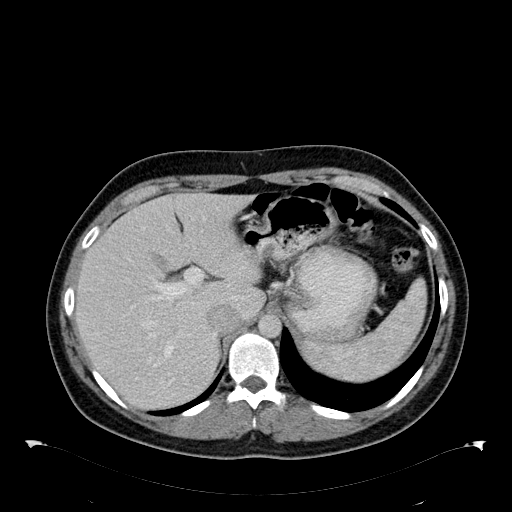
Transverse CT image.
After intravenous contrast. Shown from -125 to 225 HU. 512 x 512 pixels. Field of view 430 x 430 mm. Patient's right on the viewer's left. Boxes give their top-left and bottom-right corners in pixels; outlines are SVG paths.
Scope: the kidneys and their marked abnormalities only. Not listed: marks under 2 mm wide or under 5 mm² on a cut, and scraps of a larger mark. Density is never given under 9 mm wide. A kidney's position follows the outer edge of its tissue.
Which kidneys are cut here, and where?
The slice lies above the level of the kidneys, by less than 3 cm; no kidney tissue is cut.
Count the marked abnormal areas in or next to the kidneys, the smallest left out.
None.